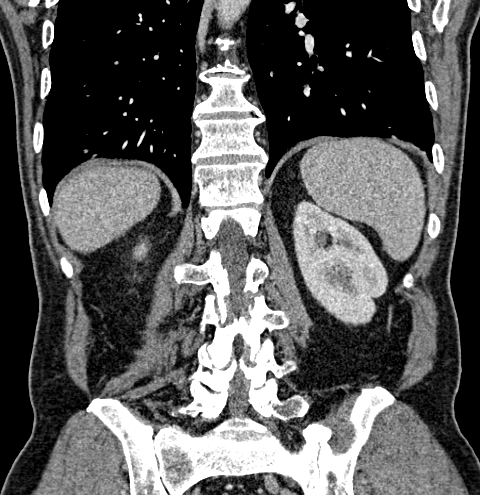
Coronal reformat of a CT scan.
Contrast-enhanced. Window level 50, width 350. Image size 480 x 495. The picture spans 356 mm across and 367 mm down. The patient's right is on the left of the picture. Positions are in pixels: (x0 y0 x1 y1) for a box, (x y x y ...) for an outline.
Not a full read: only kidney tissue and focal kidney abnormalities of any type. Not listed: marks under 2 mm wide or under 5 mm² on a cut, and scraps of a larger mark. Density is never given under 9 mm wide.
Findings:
The right renal parenchyma is at (132 245 147 261). Left kidney tissue: outline (300 202 310 202 323 211 359 230 368 241 382 266 386 270 388 275 388 284 386 289 381 296 376 297 372 300 374 303 374 314 364 322 351 324 338 319 309 291 304 282 303 274 297 261 295 240 293 234 293 226 296 221 296 208).
No focal lesion is recorded in either kidney on this cut.